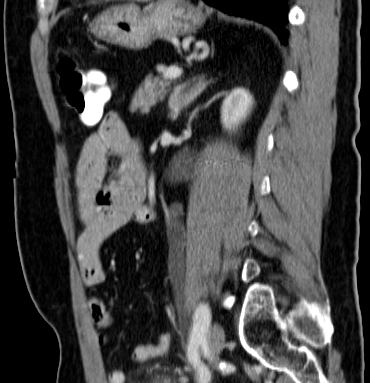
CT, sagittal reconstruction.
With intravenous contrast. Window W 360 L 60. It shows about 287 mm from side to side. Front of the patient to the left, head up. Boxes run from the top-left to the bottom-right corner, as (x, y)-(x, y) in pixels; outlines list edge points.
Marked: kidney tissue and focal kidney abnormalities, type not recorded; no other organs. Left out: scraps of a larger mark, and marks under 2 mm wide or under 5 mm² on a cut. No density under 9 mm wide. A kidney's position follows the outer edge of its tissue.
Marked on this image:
Left kidney tissue: (219, 85)-(256, 136).
The left kidney shows no marked lesion here.